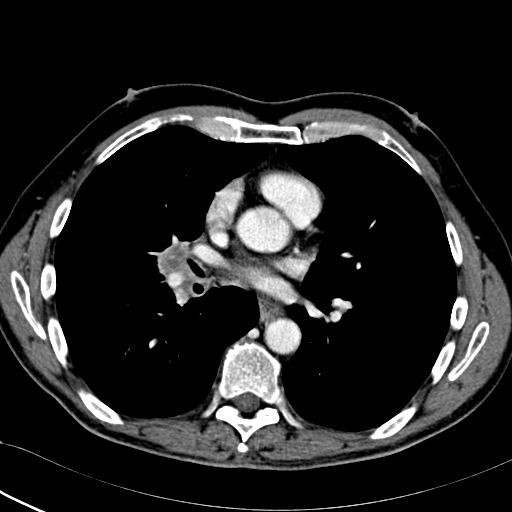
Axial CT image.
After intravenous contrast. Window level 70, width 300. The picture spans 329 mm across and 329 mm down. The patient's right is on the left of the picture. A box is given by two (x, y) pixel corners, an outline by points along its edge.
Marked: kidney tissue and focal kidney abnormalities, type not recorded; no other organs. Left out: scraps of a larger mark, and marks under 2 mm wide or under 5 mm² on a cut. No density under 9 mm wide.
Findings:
This slice is roughly 12 cm above the level of the kidney and shows no kidney.